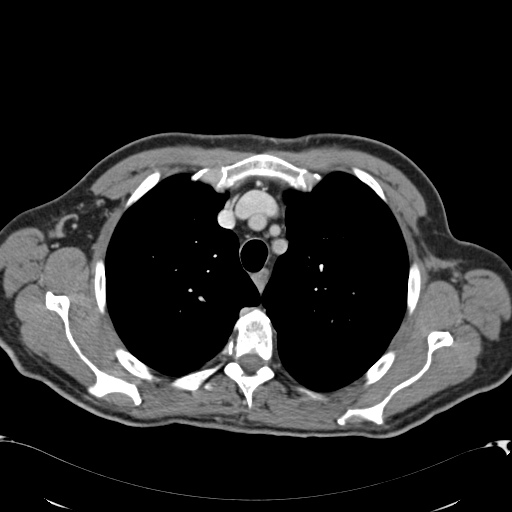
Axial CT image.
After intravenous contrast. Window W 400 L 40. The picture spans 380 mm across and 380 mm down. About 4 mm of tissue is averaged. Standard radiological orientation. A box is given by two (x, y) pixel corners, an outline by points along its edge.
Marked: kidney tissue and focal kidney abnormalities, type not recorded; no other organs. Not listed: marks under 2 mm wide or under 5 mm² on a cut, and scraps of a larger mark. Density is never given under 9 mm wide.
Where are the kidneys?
This slice is about 20 cm above the level of the kidneys and shows no kidney.
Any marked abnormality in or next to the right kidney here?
No.
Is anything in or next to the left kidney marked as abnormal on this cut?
No.